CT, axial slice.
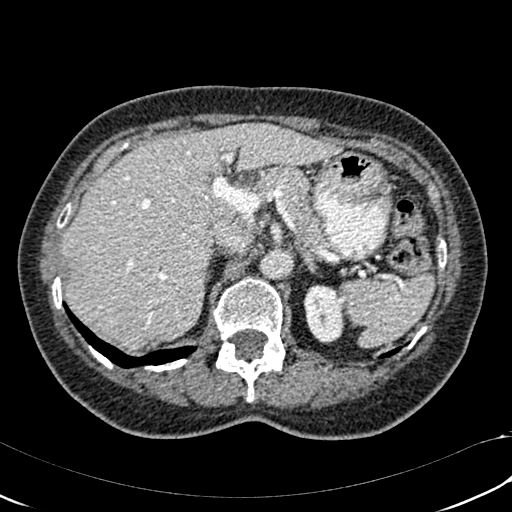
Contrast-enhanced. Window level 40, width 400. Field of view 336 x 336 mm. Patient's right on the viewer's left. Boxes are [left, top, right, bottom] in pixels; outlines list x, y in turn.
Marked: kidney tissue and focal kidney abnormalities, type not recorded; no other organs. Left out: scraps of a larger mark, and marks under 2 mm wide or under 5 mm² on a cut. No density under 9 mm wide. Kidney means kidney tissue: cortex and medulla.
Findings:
The right kidney is not seen on this cut. The left renal parenchyma is at [303, 284, 346, 345]; the slice crosses its upper pole.
The left kidney shows no marked lesion here.